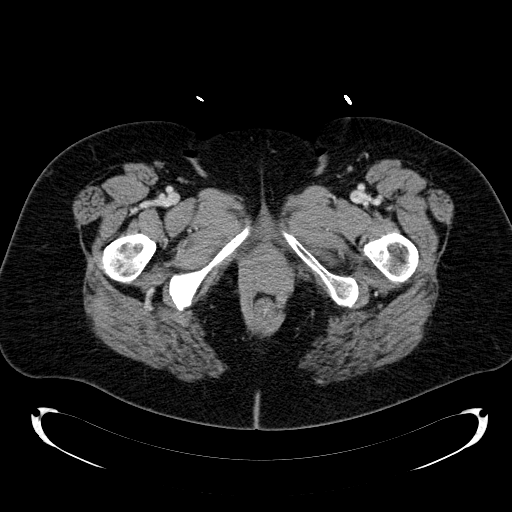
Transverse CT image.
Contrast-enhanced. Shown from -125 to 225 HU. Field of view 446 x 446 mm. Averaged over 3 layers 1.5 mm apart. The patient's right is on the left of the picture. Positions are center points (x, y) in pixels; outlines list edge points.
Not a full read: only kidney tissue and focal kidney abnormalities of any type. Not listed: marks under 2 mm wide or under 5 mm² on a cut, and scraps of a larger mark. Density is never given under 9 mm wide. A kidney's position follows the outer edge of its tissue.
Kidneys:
No kidney is on this slice, which lies about 20 cm below the level of the kidneys.